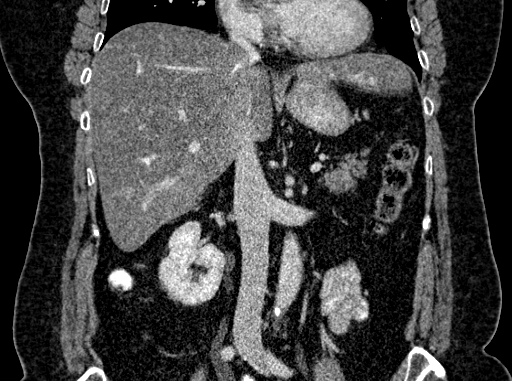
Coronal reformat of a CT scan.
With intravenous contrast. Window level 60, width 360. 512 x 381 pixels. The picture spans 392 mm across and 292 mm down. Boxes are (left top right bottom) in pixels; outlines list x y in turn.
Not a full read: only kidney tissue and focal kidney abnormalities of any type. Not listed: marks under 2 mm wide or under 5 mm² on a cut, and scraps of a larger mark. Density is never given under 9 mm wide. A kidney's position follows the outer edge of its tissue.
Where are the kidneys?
The right renal parenchyma is at (159 220 226 307). No left kidney on this image.
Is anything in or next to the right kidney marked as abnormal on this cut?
No. The right kidney shows no marked focal lesion here.
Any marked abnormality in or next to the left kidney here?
No.